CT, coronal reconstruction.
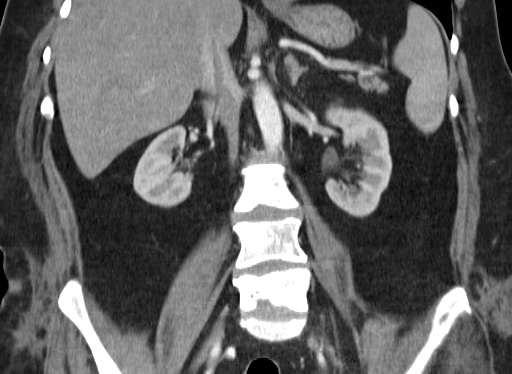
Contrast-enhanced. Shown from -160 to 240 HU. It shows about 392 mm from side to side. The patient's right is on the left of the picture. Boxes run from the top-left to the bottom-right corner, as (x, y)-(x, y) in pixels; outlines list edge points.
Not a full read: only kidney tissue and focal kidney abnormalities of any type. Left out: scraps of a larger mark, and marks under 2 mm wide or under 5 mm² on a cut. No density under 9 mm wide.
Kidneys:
The right renal parenchyma is at (131, 123)-(195, 210). Left kidney (324, 104)-(394, 219).
No abnormality is recorded in either kidney on this cut.